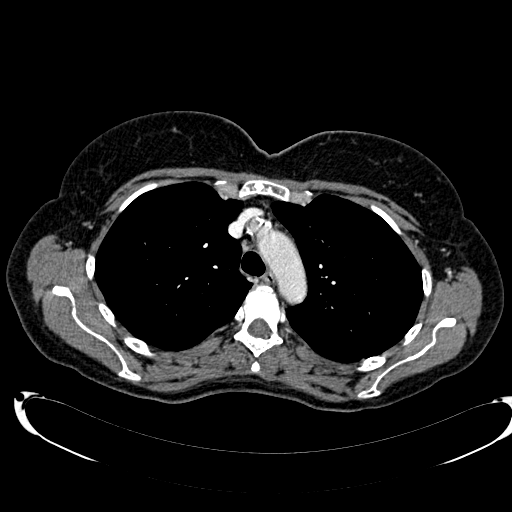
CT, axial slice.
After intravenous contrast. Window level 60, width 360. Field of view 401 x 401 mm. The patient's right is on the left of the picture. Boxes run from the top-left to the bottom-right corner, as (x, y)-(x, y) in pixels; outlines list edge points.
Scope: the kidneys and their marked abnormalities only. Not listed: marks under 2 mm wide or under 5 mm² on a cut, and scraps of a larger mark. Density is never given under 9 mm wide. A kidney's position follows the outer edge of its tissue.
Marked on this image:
This slice is roughly 21 cm above the level of the kidneys and shows no kidney.